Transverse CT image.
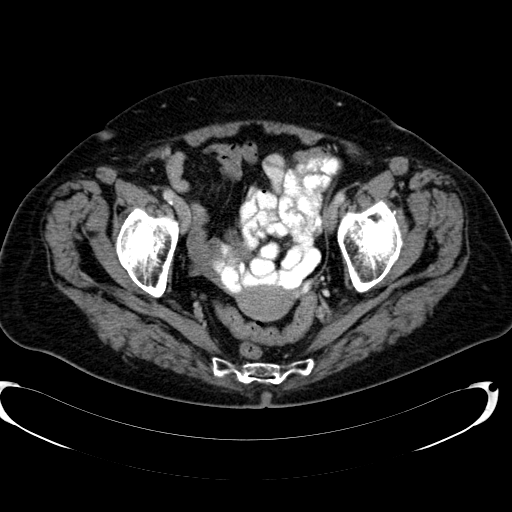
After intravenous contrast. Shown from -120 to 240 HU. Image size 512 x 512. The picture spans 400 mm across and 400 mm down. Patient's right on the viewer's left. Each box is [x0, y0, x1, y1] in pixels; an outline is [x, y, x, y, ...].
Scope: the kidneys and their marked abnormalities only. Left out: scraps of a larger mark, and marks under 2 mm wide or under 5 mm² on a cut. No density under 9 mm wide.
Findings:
This slice is about 11 cm below the level of the kidneys and shows no kidney.